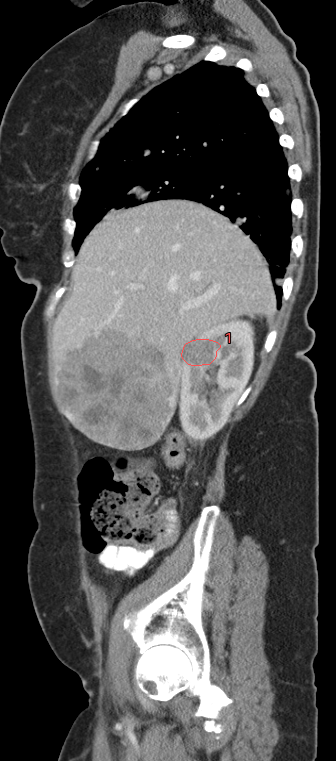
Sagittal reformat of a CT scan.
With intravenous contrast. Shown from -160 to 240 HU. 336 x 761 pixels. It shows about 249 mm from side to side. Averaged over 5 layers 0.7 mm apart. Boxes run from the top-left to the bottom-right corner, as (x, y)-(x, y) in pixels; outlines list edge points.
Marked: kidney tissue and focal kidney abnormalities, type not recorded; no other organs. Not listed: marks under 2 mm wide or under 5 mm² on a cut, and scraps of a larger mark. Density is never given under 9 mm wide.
Right kidney tissue: outline (231, 321) (246, 321) (253, 328) (254, 362) (252, 373) (245, 388) (233, 407) (231, 415) (224, 427) (208, 440) (200, 443) (194, 442) (186, 436) (183, 431) (180, 420) (183, 363) (184, 361) (192, 364) (201, 364) (210, 362) (214, 358) (215, 351) (219, 347) (219, 346) (212, 342) (196, 340) (204, 331) (214, 326).
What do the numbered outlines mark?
1. The right kidney has a focal abnormality of 28 by 18 mm, anterior part, average density 65 HU, darker than the nearby kidney tissue (about 90 HU).